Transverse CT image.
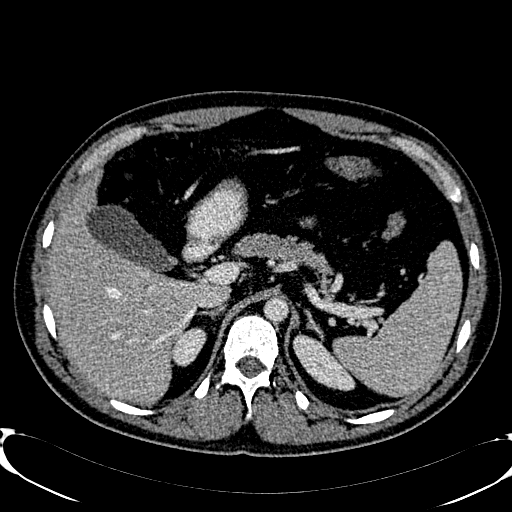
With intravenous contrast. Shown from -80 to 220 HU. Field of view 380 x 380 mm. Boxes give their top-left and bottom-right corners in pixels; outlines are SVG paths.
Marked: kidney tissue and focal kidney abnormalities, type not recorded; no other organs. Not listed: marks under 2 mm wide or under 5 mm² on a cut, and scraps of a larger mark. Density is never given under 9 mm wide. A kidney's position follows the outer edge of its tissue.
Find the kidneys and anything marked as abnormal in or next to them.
The right renal parenchyma is at x1=172 y1=327 x2=207 y2=366; the slice crosses its upper pole. Left kidney tissue: x1=291 y1=335 x2=355 y2=391; the slice crosses its upper pole.
No lesion is recorded in either kidney on this cut.